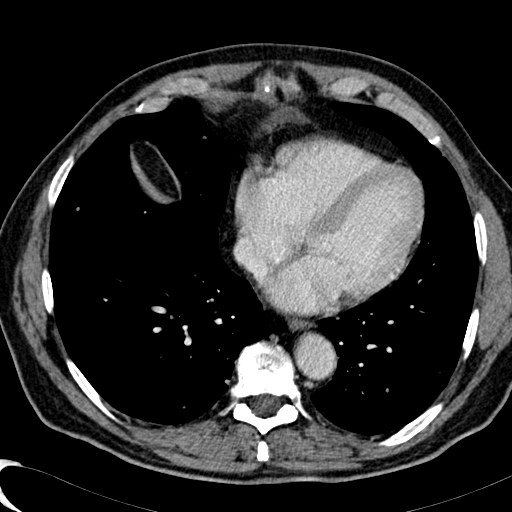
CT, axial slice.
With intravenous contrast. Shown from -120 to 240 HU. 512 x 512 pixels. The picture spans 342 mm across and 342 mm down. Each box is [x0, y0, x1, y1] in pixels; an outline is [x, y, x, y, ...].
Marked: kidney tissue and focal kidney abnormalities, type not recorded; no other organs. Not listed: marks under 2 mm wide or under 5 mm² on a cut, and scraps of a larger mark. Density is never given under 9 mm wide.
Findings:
This slice is roughly 9 cm above the level of the kidneys and shows no kidney.